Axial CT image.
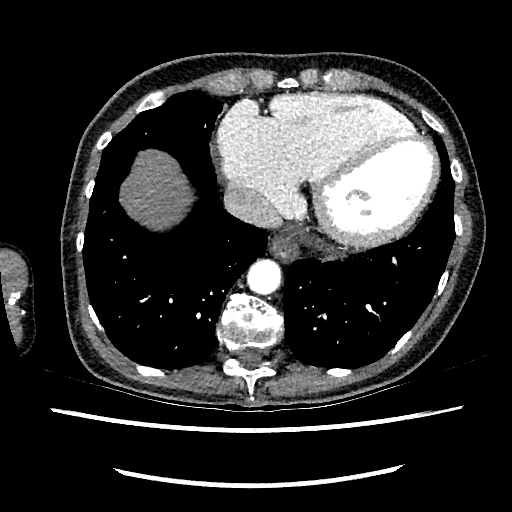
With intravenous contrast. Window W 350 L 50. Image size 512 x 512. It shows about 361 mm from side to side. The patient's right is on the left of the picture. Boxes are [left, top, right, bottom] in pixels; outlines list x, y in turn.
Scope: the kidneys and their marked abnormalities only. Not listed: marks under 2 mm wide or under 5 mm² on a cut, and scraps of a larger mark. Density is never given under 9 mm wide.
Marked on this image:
This slice is less than 3 cm above the level of the kidneys and shows no kidney.